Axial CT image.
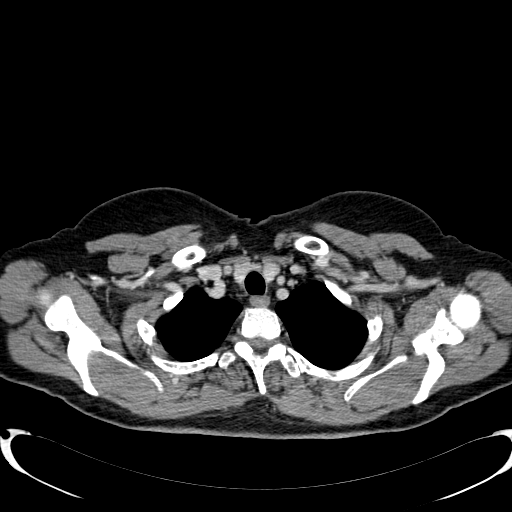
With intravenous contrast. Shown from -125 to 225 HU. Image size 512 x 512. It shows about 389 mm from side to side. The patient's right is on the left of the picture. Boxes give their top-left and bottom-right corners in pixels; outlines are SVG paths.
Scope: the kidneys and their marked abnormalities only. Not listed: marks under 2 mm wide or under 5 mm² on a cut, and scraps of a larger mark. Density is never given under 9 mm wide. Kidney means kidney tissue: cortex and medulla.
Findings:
No kidney is on this slice, which lies about 23 cm above the level of the kidneys.